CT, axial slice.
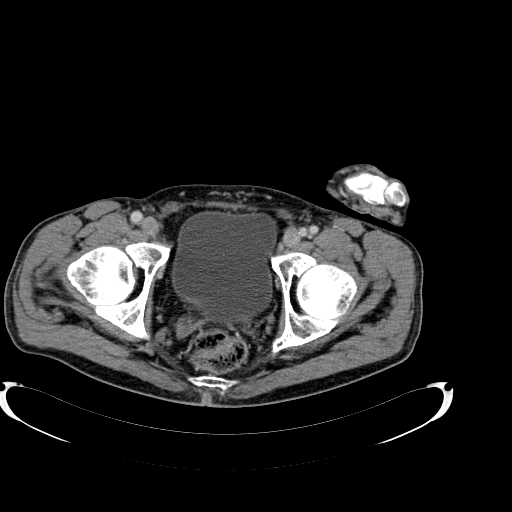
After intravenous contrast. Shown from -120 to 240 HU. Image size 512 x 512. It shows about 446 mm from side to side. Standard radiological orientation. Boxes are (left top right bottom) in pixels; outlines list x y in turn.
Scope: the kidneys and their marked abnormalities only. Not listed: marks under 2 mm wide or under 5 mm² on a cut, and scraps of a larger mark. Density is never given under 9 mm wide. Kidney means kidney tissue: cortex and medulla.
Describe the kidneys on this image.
This slice is about 16 cm below the level of the kidneys and shows no kidney.